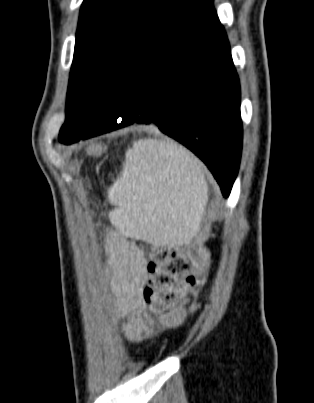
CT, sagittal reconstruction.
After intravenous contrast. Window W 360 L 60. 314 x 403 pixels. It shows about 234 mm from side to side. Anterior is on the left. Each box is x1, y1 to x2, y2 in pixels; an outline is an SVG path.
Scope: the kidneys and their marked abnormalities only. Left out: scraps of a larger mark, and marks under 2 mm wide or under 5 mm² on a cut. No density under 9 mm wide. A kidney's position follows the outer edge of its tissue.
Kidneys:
No left kidney tissue is outlined on this cut, only the focal lesion.
Left renal focal lesion, at x1=206 y1=210 x2=216 y2=221; seen only at its margin on this cut.